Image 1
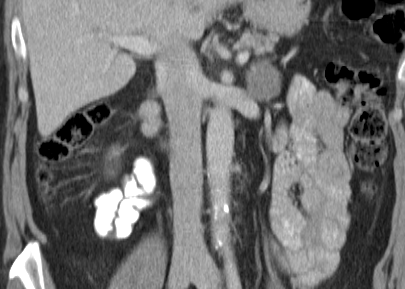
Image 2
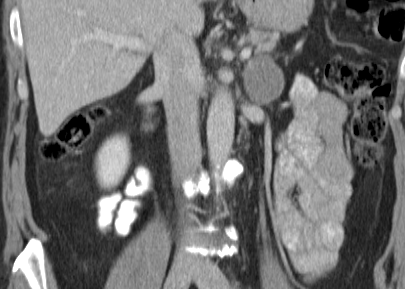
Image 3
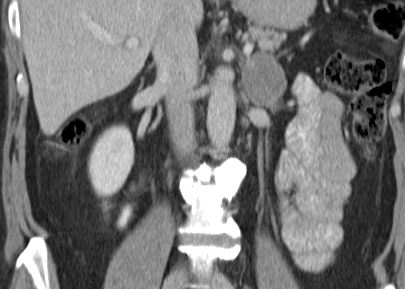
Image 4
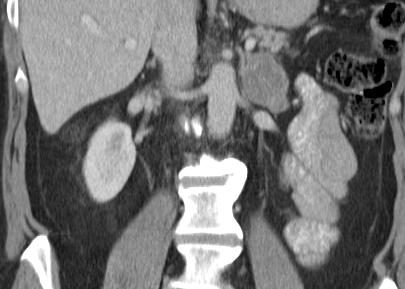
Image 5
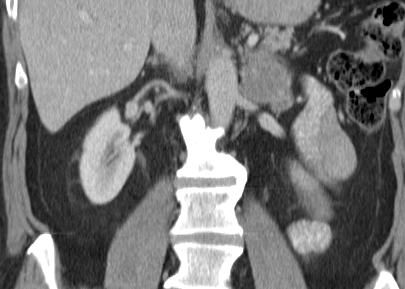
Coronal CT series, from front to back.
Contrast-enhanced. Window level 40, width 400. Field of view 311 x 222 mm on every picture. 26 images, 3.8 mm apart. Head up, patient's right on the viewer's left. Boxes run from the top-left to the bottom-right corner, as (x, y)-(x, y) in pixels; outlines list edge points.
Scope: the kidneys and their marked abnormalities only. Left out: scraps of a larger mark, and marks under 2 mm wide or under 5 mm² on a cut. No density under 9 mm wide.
The right kidney comes into view on image 2. On image 5, right kidney (78, 106)-(137, 207). Images 1 to 5: no focal abnormality recorded.
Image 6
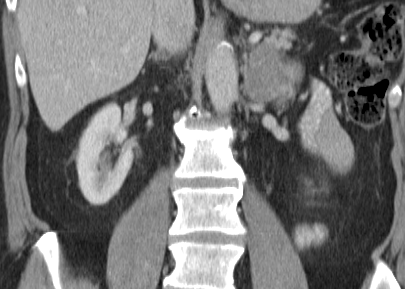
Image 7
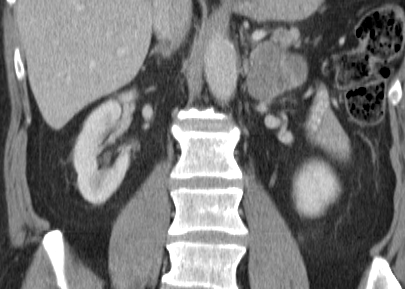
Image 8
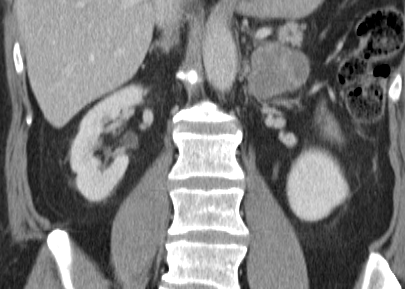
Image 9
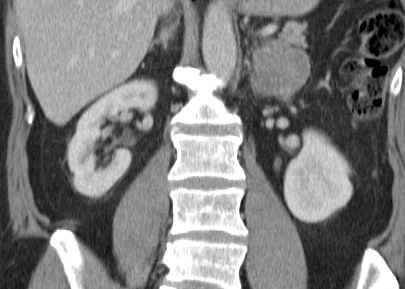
Left kidney: first seen on image 7. Image 8: right kidney (68, 84)-(145, 204) and left kidney (285, 148)-(350, 224). No focal abnormality is marked on images 6 to 9.
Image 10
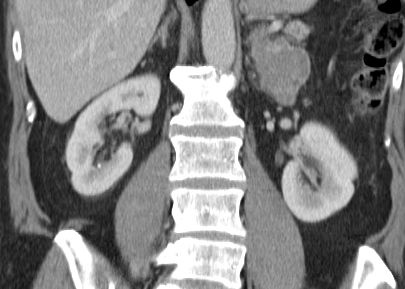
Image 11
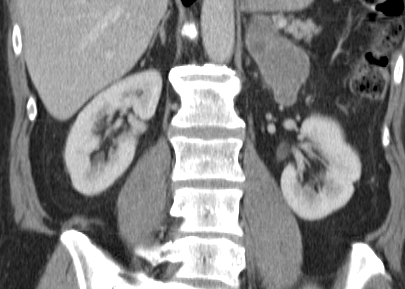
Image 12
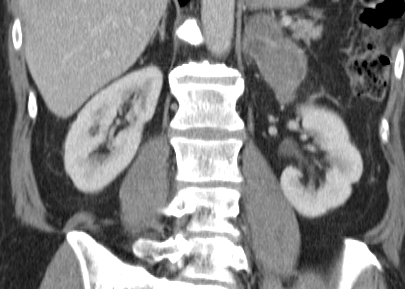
On image 10, right kidney (63, 74)-(161, 199) and left kidney (281, 120)-(359, 226). No focal abnormality is marked on images 10 to 12.
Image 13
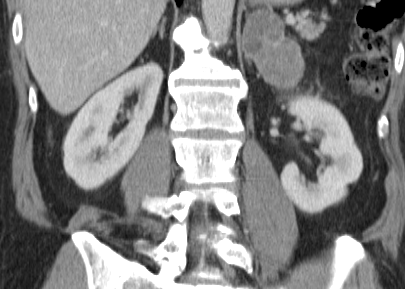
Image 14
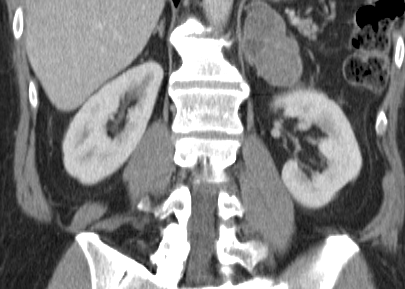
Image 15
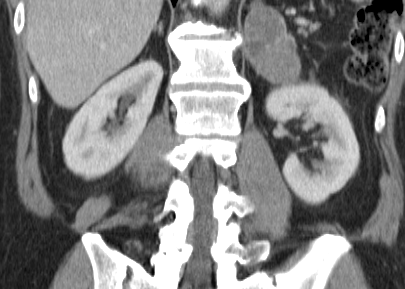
Image 13: right kidney (62, 61)-(165, 191) and left kidney (279, 94)-(364, 215). No focal abnormality is marked on images 13 to 15.
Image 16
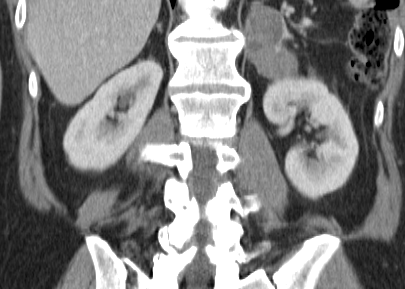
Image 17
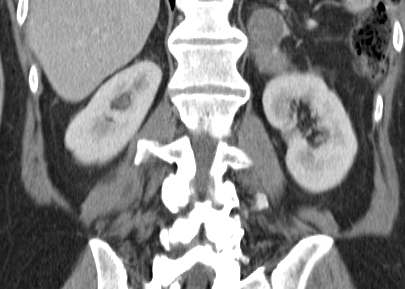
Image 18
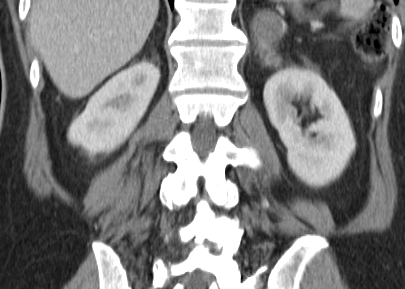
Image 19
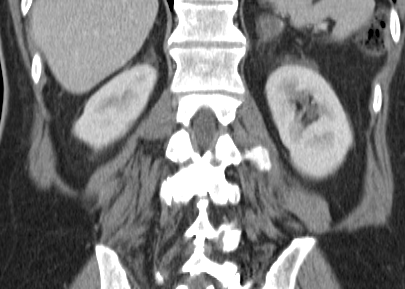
On image 16, right kidney (61, 55)-(165, 172) and left kidney (261, 76)-(360, 200). Images 16 to 19: no focal abnormality recorded.
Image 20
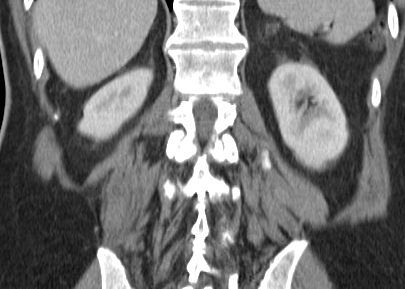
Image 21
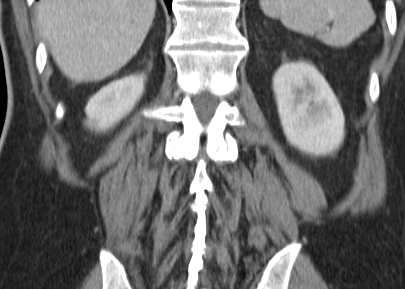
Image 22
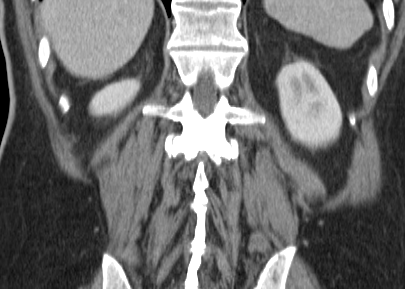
On image 20, right kidney (77, 67)-(154, 144) and left kidney (266, 61)-(351, 172). No focal abnormality is marked on images 20 to 22.
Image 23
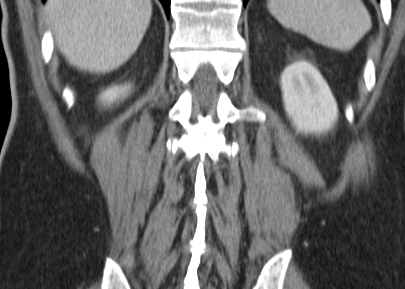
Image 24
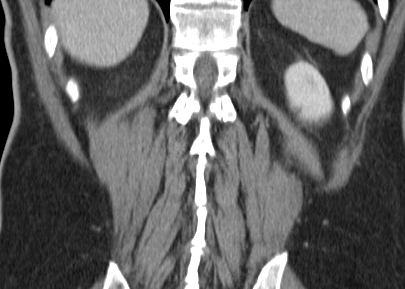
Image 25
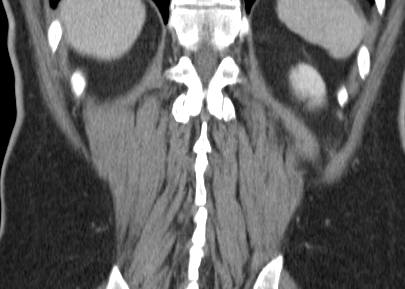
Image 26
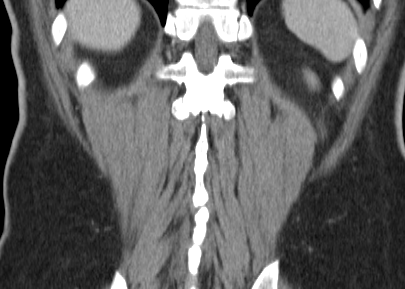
On image 23, right kidney (98, 84)-(131, 106) and left kidney (279, 57)-(341, 137). Images 23 to 26: no focal abnormality recorded. The right kidney ends on image 23. Left kidney: last seen on image 26.
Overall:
Right kidney: about 12.5 cm long, about 200 mL of kidney tissue, no marked focal abnormalities.
The left kidney measures about 14 cm from pole to pole (tissue volume about 200 mL), with no marked focal abnormalities.